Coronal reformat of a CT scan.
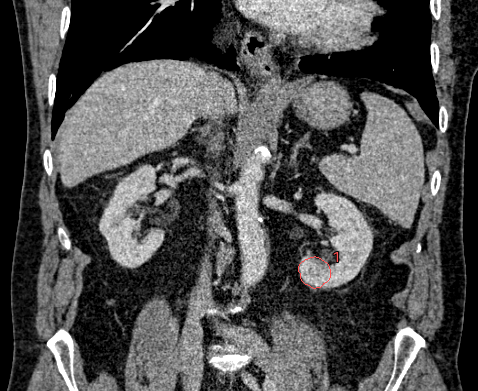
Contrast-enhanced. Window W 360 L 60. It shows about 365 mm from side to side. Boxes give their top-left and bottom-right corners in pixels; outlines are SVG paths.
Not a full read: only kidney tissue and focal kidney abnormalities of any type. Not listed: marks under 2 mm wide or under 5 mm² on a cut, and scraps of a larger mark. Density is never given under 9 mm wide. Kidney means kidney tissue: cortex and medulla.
Right kidney x1=98 y1=163 x2=165 y2=270. Left kidney tissue: outline M322 192H330L341 197H344L357 207L370 227L372 236L374 238L370 255L362 269L354 278L348 282L337 287H333L331 289L321 286L329 277L328 266H332L338 260V253L337 249L332 244V236L341 232L343 230L337 225H331L328 218L322 211H320L317 208L315 203L316 197Z.
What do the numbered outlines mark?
1. 23 x 21 mm abnormality of the left kidney, medial part, average density 115 HU, close to the kidney tissue beside it (about 125 HU).